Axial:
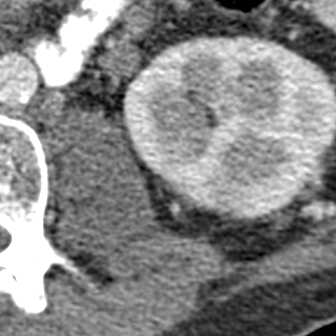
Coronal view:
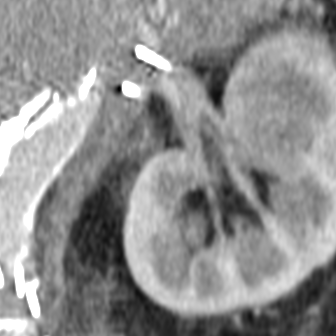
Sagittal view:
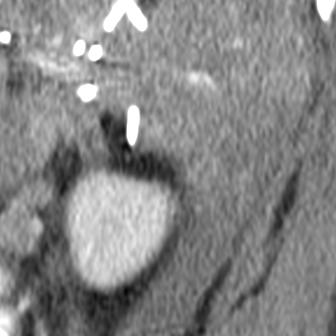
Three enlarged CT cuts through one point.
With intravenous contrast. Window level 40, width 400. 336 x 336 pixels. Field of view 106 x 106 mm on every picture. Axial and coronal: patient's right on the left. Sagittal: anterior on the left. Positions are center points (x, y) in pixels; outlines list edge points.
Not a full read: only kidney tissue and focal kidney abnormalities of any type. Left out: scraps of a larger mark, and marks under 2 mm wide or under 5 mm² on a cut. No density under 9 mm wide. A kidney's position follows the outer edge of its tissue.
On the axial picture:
Left kidney tissue: outline (226, 38) (233, 38) (238, 41) (274, 43) (282, 50) (298, 55) (302, 59) (310, 62) (319, 71) (329, 86) (335, 105) (335, 133) (320, 151) (315, 166) (305, 177) (303, 189) (288, 202) (279, 204) (270, 211) (243, 213) (241, 211) (231, 211) (221, 206) (196, 199) (181, 186) (158, 173) (145, 160) (144, 154) (133, 138) (130, 126) (126, 122) (126, 97) (140, 81) (145, 71) (156, 60) (175, 50) (175, 46) (184, 41) (222, 41), at the level of its lower pole.
No focal abnormality is marked in the left kidney on this image.
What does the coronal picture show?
Left kidney tissue: outline (273, 37) (307, 38) (317, 45) (328, 49) (335, 62) (335, 248) (326, 262) (320, 262) (314, 266) (285, 295) (276, 296) (266, 304) (252, 305) (247, 309) (237, 310) (225, 315) (177, 314) (167, 306) (154, 300) (133, 274) (132, 264) (126, 247) (127, 210) (131, 197) (139, 184) (143, 168) (155, 158) (166, 157) (176, 153) (196, 153) (215, 169) (217, 189) (215, 194) (211, 195) (205, 183) (196, 179) (194, 185) (185, 194) (182, 203) (185, 214) (198, 218) (207, 244) (210, 246) (218, 233) (234, 233) (247, 225) (257, 224) (261, 221) (258, 214) (251, 207) (251, 198) (236, 188) (229, 169) (252, 164) (244, 160) (252, 146) (240, 137) (228, 122) (227, 97) (231, 79) (237, 73) (247, 54) (261, 43).
No focal lesion is recorded in the left kidney on this cut.
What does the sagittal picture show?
Left kidney tissue: outline (111, 175) (119, 175) (129, 180) (155, 187) (168, 201) (173, 215) (159, 236) (159, 246) (151, 250) (149, 255) (144, 258) (134, 276) (115, 283) (100, 284) (90, 280) (83, 274) (82, 265) (77, 260) (78, 251) (72, 246) (74, 236) (69, 228) (71, 222) (67, 212) (73, 205) (71, 197) (80, 182) (92, 176).
No focal abnormality is marked in the left kidney on this image.